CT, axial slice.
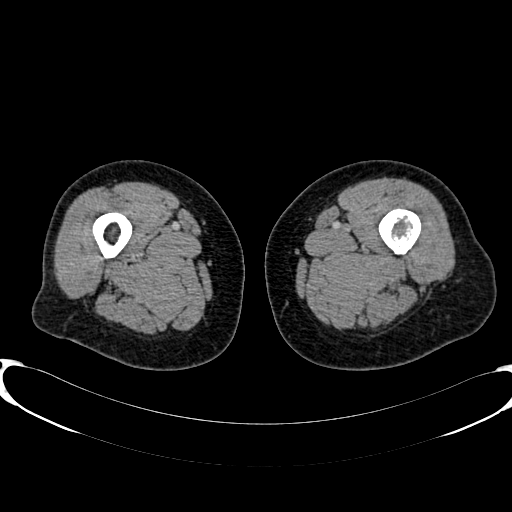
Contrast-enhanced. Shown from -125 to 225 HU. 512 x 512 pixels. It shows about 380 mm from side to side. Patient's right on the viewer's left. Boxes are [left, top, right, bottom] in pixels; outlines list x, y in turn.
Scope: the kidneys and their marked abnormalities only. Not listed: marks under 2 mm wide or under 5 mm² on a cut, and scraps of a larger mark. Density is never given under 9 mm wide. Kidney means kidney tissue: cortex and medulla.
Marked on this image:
No kidney is on this slice, which lies about 30 cm below the level of the kidneys.